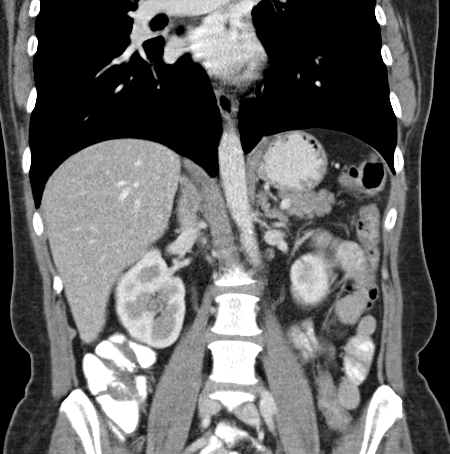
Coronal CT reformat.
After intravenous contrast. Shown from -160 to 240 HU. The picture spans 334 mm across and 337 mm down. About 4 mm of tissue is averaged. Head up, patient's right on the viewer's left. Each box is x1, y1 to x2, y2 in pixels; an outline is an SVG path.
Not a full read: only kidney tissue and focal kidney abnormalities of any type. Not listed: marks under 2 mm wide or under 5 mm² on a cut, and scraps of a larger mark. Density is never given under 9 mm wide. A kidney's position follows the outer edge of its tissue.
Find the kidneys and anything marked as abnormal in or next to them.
Right kidney tissue: x1=114 y1=247 x2=187 y2=349. Left kidney x1=289 y1=253 x2=329 y2=306.
No abnormality is recorded in either kidney on this cut.